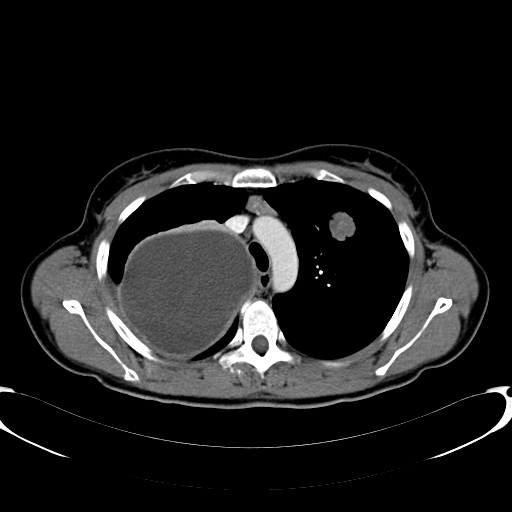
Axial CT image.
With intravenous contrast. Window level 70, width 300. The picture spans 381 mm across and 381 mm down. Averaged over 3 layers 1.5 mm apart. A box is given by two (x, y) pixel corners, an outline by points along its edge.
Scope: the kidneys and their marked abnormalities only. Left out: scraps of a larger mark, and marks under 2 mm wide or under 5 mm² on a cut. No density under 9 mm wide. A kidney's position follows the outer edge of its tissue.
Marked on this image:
This slice is about 18 cm above the level of the kidneys and shows no kidney.